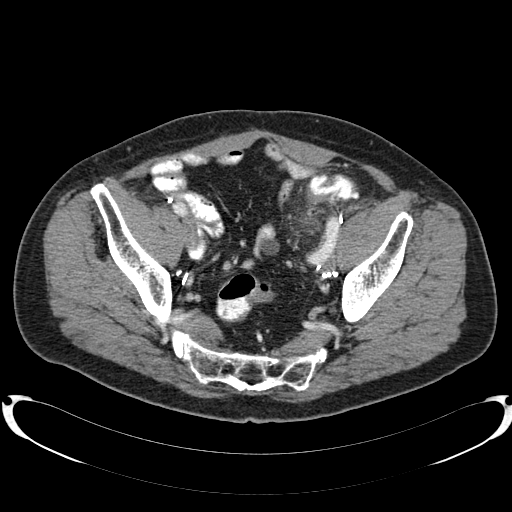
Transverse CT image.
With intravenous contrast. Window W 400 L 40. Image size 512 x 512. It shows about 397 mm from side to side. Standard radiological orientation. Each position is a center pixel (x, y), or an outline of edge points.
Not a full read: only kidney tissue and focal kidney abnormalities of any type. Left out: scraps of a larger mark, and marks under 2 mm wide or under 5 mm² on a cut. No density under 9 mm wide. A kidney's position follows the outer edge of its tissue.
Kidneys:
No kidney is on this slice, which lies roughly 11 cm below the level of the kidneys.